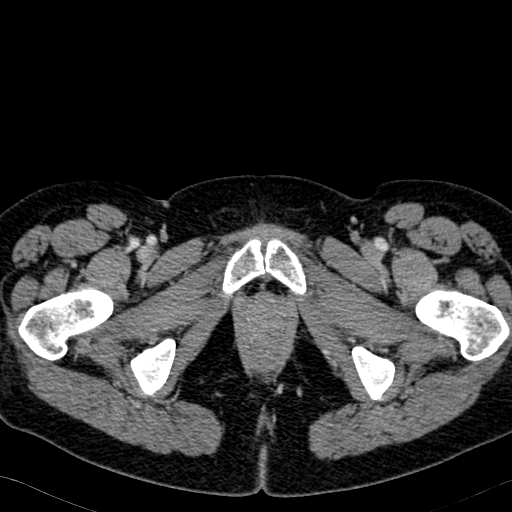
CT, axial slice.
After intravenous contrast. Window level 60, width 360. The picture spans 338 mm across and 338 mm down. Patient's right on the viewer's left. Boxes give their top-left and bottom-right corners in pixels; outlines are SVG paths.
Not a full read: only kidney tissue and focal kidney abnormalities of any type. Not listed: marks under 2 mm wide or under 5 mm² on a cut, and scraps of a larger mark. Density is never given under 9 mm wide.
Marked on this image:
No kidney is on this slice, which lies about 20 cm below the level of the kidneys.